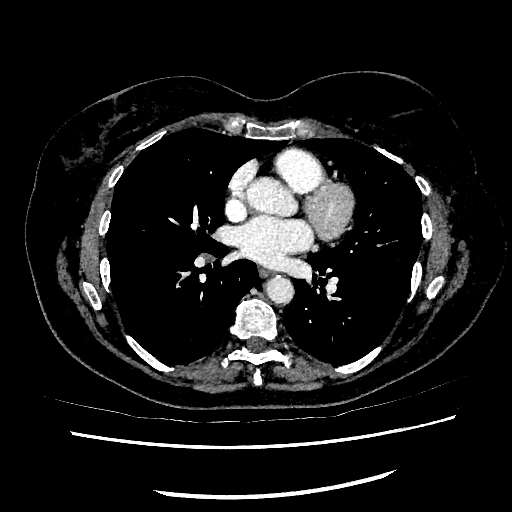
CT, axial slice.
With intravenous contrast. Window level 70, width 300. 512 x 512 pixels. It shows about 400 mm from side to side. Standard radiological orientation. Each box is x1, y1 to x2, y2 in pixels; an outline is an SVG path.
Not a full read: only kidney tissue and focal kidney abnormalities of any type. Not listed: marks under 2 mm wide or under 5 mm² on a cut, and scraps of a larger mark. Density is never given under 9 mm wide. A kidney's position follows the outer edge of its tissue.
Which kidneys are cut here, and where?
No kidney is on this slice, which lies roughly 10 cm above the level of the kidneys.
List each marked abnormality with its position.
None.